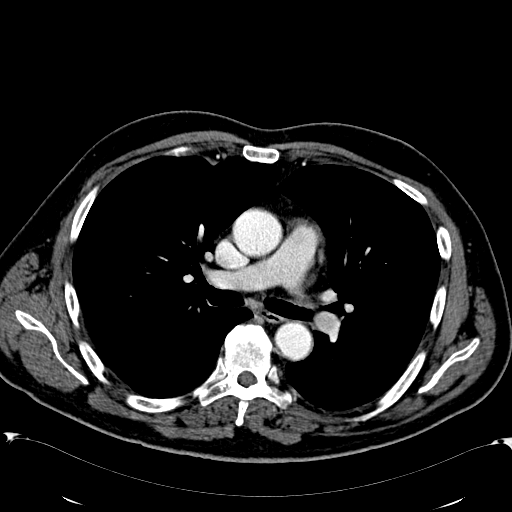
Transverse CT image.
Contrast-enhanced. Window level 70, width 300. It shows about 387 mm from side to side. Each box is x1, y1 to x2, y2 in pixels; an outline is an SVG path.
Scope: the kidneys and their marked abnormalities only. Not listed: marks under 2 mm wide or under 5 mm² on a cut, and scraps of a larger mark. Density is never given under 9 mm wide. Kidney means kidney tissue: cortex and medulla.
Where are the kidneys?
No kidney is on this slice, which lies about 14 cm above the level of the kidneys.
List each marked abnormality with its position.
None.